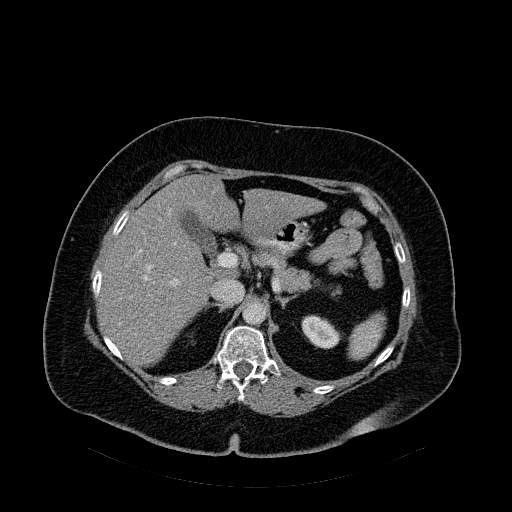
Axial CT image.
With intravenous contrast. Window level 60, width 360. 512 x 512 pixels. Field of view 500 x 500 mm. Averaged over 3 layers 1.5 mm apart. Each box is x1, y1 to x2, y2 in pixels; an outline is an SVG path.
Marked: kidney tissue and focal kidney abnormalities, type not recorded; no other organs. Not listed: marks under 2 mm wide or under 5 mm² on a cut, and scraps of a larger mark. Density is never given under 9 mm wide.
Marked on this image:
This cut lies at the very end of the right kidney. Left kidney x1=301 y1=315 x2=341 y2=350, cut through its upper third.
No focal abnormality is recorded in the left kidney on this cut.